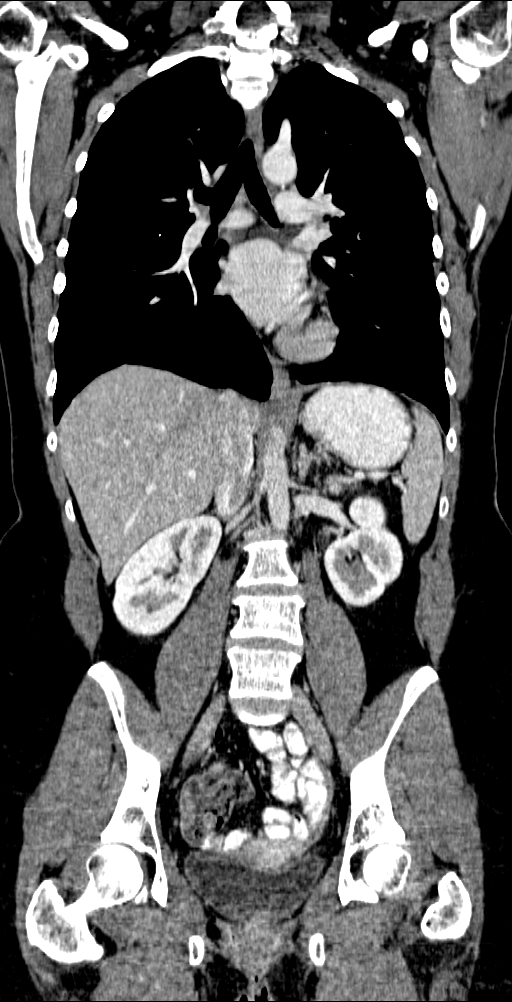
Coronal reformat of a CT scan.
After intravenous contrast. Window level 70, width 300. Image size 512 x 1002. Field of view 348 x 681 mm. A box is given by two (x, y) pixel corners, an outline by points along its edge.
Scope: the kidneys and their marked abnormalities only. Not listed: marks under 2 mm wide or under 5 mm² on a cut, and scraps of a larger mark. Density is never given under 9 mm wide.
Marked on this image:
Right kidney tissue: (112, 514)-(224, 638). Left kidney (323, 497)-(405, 609).
No focal abnormality is marked in either kidney on this image.